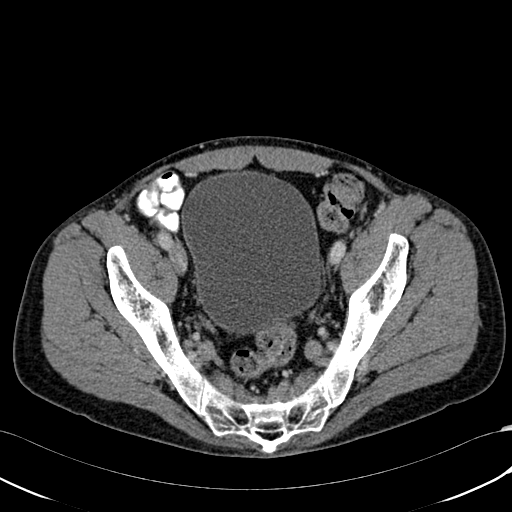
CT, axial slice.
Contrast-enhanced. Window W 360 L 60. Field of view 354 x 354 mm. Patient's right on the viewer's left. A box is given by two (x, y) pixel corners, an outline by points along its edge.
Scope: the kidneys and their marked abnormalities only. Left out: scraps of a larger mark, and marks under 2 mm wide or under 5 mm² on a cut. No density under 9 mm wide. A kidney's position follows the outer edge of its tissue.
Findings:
No kidney is on this slice, which lies roughly 12 cm below the level of the kidneys.